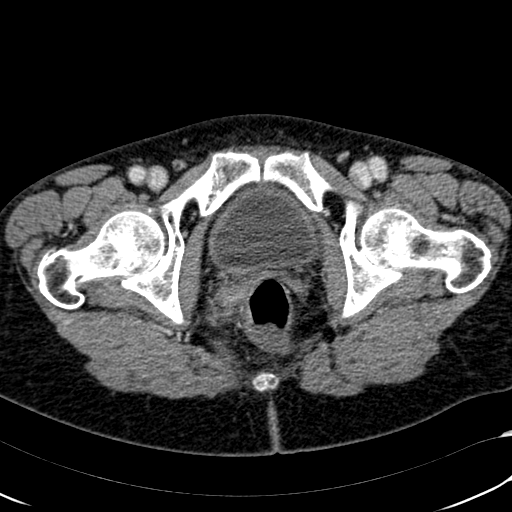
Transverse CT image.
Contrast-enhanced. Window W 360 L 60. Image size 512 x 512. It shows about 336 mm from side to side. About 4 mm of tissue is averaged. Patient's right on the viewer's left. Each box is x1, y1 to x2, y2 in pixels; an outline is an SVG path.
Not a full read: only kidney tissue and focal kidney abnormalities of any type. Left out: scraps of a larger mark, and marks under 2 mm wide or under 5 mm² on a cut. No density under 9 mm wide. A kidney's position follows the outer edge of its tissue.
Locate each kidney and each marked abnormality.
This slice is about 17 cm below the level of the kidneys and shows no kidney.